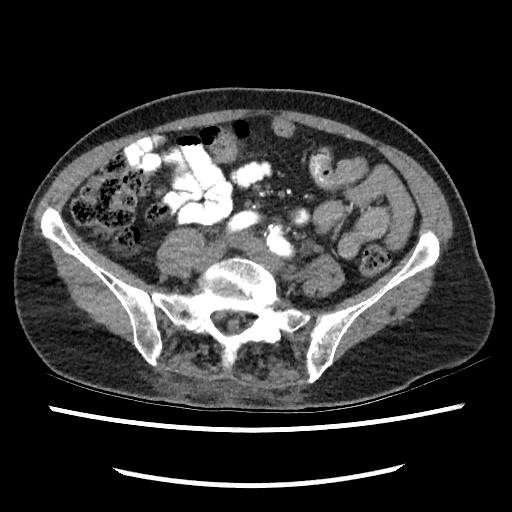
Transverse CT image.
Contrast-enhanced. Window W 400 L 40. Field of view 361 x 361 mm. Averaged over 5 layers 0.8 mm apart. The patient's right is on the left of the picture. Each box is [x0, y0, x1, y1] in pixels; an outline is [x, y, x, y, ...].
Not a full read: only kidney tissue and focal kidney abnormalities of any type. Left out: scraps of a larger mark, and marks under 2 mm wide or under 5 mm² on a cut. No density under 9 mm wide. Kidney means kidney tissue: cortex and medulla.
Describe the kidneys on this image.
This slice is less than 3 cm below the level of the kidneys and shows no kidney.